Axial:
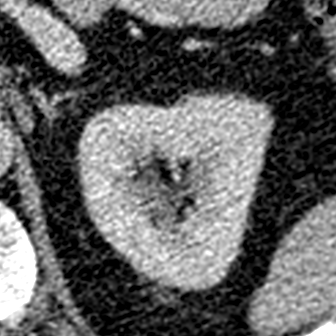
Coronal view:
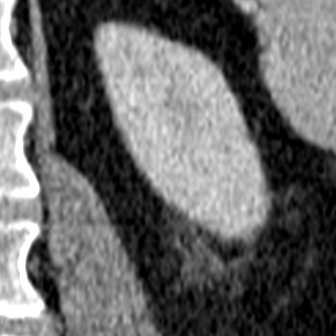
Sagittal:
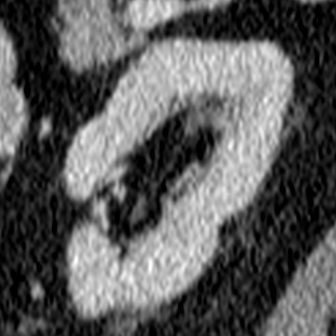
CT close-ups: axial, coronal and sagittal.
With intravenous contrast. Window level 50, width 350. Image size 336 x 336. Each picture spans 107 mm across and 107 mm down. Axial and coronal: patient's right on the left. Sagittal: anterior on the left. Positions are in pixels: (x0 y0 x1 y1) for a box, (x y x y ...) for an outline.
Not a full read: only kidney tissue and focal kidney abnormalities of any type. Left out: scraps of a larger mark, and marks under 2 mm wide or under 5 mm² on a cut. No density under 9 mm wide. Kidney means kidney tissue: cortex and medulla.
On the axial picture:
Left kidney tissue: (75 93 270 293).
No focal abnormality is marked in the left kidney on this image.
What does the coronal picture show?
Left kidney (92 19 266 238).
No focal lesion is recorded in the left kidney on this cut.
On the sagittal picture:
Left kidney (64 36 295 318).
No focal lesion is recorded in the left kidney on this cut.